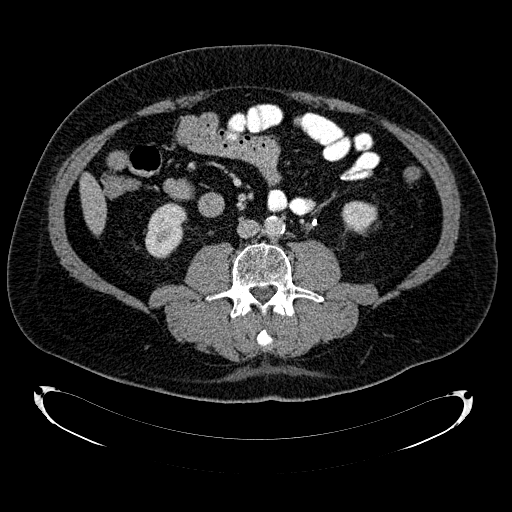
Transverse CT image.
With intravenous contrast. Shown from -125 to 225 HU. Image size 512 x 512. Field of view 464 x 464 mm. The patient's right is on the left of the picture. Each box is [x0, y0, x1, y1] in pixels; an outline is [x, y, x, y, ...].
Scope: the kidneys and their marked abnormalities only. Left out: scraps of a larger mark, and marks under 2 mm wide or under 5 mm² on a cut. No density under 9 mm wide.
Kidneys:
Right kidney tissue: outline [167, 204, 175, 204, 182, 208, 184, 211, 186, 219, 182, 223, 183, 235, 179, 245, 169, 256, 157, 257, 150, 254, 146, 248, 146, 235, 149, 223, 154, 212, 160, 206], at the level of its lower pole. Left kidney tissue: outline [351, 202, 361, 202, 365, 204, 372, 205, 375, 207, 377, 211, 376, 219, 373, 221, 372, 224, 364, 230, 356, 231, 348, 226, 344, 221, 343, 212, 345, 205].
No lesion is recorded in either kidney on this cut.